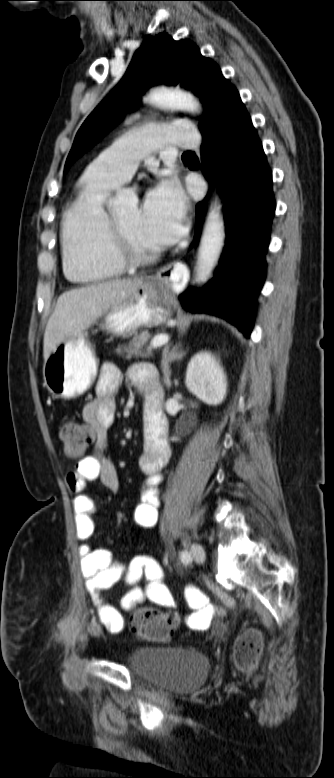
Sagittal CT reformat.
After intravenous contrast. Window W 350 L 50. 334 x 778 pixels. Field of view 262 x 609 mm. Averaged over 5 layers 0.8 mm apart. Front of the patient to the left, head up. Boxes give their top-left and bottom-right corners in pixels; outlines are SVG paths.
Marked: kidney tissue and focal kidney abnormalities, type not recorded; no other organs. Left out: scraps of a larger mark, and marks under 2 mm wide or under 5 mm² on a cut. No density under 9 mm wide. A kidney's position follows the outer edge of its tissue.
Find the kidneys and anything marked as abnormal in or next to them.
Left kidney tissue: outline M199 351H210L216 355L226 374L227 394L224 400L220 404L215 406L206 404L196 398L187 390L185 385L186 370L189 362L191 358Z.
The left kidney shows no marked focal lesion here.